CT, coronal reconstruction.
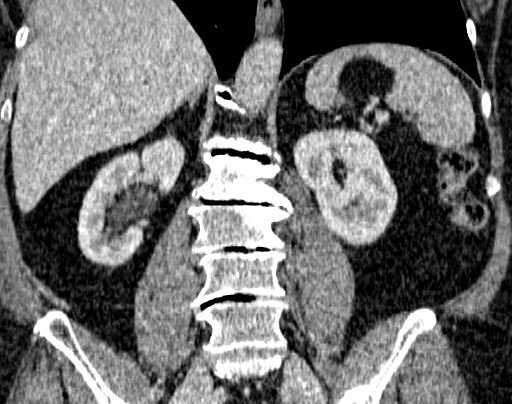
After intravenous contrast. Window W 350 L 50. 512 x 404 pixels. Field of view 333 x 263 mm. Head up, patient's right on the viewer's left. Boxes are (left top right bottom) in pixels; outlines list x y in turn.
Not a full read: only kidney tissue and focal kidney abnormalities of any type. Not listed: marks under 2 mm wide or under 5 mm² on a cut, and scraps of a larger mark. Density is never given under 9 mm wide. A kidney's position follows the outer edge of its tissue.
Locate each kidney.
Right kidney (76 136 187 270). Left kidney tissue: (292 127 399 246).
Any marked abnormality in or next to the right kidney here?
No. The right kidney shows no marked focal abnormality here.
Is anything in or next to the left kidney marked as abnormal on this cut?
No. No focal abnormality is marked in the left kidney on this image.